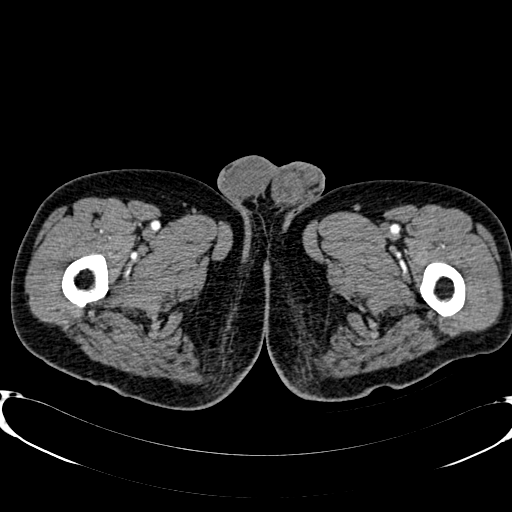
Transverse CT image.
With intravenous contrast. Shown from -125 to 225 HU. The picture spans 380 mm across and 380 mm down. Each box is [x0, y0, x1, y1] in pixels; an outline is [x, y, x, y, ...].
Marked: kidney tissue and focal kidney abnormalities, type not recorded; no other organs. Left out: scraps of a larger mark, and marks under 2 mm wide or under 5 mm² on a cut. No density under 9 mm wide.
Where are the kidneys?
The slice lies below the level of the kidneys, by roughly 29 cm; no kidney tissue is cut.
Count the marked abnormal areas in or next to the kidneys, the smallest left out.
None.